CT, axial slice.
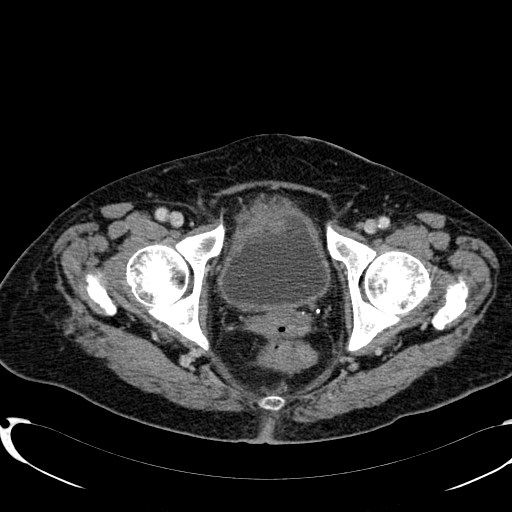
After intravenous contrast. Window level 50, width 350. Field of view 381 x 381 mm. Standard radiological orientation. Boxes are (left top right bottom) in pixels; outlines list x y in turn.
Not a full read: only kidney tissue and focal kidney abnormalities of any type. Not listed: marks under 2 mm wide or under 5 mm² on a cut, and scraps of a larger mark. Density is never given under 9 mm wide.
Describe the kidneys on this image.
This slice is about 15 cm below the level of the kidneys and shows no kidney.